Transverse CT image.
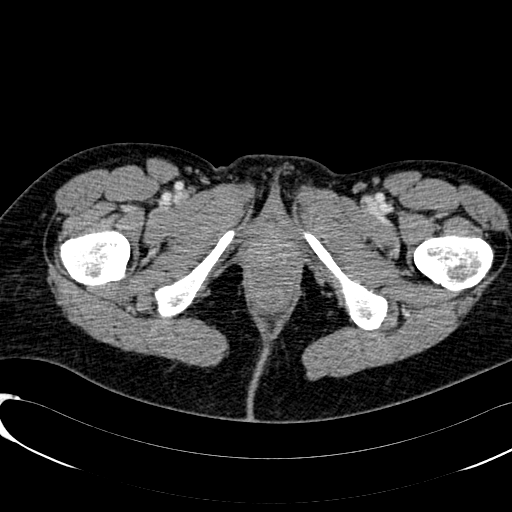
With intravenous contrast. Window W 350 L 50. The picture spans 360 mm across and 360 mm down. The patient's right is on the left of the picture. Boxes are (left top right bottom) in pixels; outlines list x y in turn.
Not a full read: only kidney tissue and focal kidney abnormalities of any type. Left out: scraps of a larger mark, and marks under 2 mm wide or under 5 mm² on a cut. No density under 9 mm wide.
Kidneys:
The slice lies below the level of the kidneys, by about 21 cm; no kidney tissue is cut.